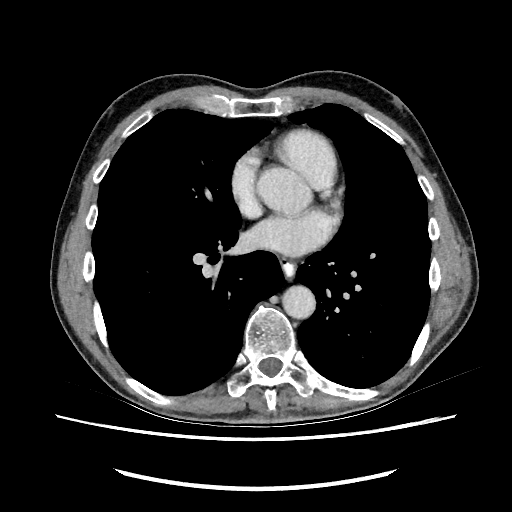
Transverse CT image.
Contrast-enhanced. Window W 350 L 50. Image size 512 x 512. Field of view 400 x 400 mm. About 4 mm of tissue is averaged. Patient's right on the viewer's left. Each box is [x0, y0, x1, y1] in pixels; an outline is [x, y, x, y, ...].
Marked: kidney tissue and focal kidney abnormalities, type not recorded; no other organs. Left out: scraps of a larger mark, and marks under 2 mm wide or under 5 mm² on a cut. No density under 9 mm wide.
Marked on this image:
The slice lies above the level of the kidneys, by roughly 10 cm; no kidney tissue is cut.